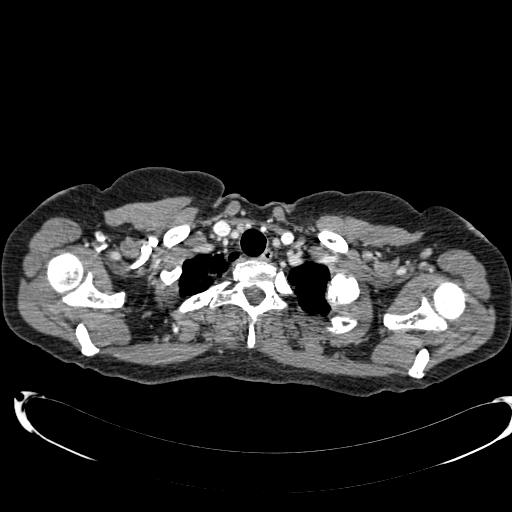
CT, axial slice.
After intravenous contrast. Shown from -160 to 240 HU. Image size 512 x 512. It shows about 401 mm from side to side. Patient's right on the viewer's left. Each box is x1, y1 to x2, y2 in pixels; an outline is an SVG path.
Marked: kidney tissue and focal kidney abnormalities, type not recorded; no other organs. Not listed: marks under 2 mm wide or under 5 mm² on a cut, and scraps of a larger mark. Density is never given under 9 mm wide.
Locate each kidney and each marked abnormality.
This slice is roughly 27 cm above the level of the kidneys and shows no kidney.